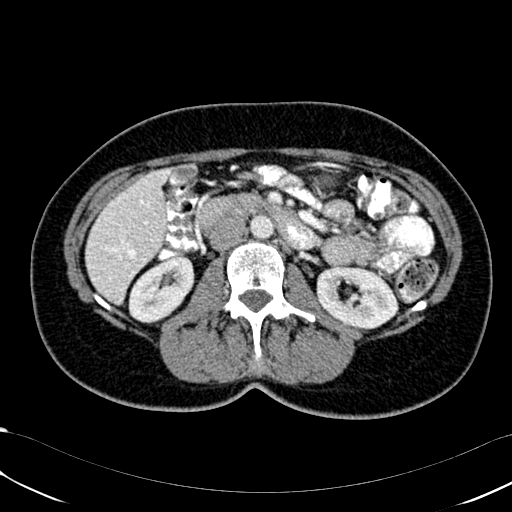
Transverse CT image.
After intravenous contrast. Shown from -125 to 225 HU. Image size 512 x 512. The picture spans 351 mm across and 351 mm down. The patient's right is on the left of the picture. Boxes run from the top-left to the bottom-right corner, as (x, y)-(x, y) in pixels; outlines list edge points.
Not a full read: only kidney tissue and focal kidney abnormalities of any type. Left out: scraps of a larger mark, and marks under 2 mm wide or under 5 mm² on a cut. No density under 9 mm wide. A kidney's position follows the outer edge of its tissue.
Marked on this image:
Right kidney tissue: outline (178, 257) (187, 258) (193, 265) (194, 280) (190, 290) (188, 291) (187, 295) (184, 297) (182, 302) (179, 304) (177, 309) (173, 311) (168, 317) (164, 317) (156, 322) (143, 322) (139, 319) (134, 318) (130, 312) (130, 298) (131, 292) (133, 291) (134, 286) (139, 281) (140, 277) (147, 271) (151, 270) (156, 265) (161, 264) (163, 261) (167, 260) (168, 258). Left kidney tissue: outline (335, 267) (363, 268) (364, 270) (372, 271) (374, 274) (381, 277) (384, 280) (384, 282) (387, 283) (391, 291) (394, 293) (394, 297) (397, 300) (397, 312) (395, 313) (394, 317) (389, 319) (387, 322) (380, 325) (379, 327) (372, 328) (371, 330) (366, 330) (365, 328) (353, 327) (352, 325) (346, 324) (340, 319) (333, 317) (322, 306) (321, 301) (318, 298) (318, 277) (324, 271).
No focal abnormality is marked in either kidney on this image.